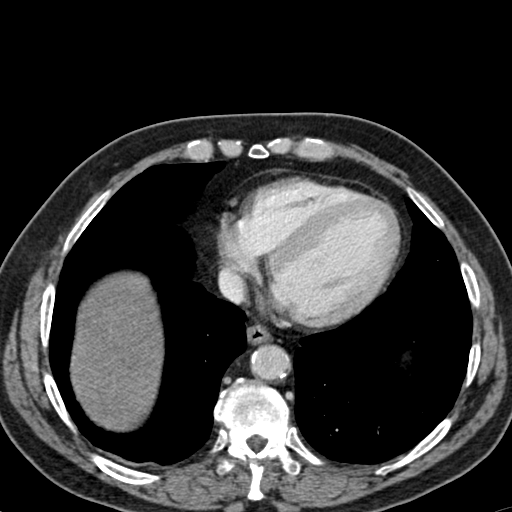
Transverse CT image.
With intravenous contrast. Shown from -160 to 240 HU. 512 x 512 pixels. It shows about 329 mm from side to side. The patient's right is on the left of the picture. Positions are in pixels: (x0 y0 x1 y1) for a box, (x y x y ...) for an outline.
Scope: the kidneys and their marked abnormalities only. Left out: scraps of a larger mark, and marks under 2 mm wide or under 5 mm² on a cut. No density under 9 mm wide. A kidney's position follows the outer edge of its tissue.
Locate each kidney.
This slice is about 5 cm above the level of the kidneys and shows no kidney.
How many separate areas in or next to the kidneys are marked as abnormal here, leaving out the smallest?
None.